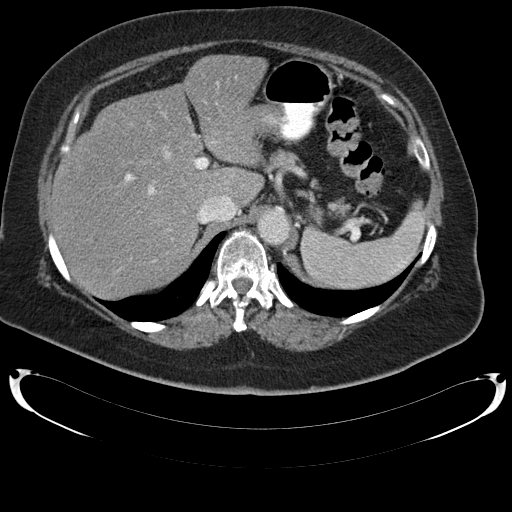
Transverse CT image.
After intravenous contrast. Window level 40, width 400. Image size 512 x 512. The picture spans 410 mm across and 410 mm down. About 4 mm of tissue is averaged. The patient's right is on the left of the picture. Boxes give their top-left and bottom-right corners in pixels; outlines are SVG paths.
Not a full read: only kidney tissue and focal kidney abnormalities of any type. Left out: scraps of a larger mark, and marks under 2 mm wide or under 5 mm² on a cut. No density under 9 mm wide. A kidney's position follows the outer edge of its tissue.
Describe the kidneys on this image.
This slice is about 4 cm above the level of the kidney and shows no kidney.